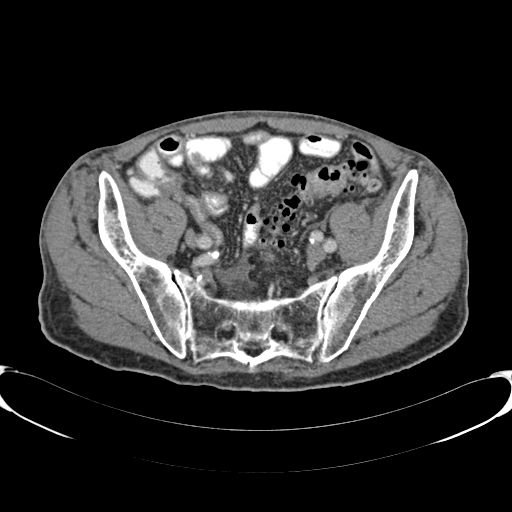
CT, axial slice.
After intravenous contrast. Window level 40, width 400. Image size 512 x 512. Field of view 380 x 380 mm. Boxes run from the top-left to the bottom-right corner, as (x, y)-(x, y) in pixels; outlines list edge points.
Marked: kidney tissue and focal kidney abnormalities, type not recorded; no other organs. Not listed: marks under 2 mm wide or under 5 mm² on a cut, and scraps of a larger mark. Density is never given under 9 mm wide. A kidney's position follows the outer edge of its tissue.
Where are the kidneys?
No kidney is on this slice, which lies roughly 12 cm below the level of the kidneys.
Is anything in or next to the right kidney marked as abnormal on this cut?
No.
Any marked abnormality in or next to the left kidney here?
No.